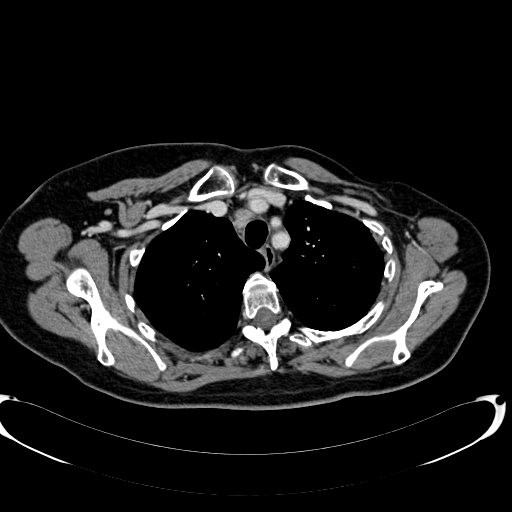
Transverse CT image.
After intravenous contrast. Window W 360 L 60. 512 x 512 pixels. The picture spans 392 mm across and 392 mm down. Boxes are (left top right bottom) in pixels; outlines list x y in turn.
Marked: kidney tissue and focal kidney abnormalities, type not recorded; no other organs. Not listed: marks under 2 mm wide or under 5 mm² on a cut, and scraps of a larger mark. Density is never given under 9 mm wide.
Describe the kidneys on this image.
This slice is roughly 21 cm above the level of the kidneys and shows no kidney.